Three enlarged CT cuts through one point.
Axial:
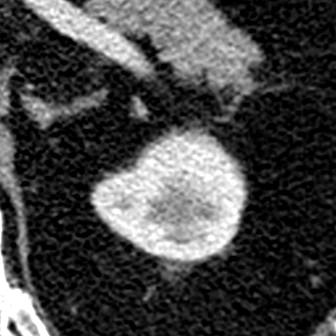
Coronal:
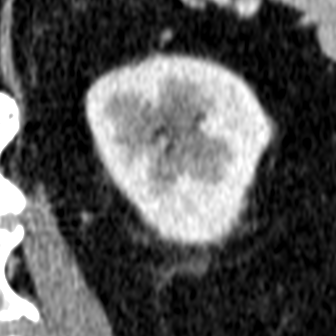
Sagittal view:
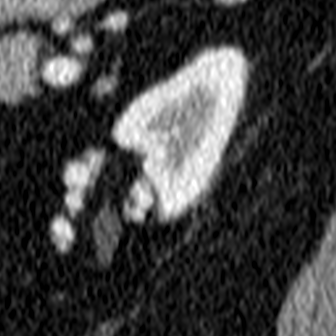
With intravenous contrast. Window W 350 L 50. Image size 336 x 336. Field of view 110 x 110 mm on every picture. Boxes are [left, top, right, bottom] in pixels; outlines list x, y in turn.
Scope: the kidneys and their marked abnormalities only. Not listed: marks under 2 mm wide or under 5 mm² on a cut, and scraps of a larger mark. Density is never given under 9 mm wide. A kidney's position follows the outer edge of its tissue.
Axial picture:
The left renal parenchyma is at [86, 125, 249, 267], at the level of its upper pole.
The left kidney shows no marked focal abnormality here.
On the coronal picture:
Left kidney tissue: [84, 50, 276, 249].
No focal abnormality is marked in the left kidney on this image.
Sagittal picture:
Left kidney tissue: [111, 39, 251, 222].
The left kidney shows no marked focal abnormality here.